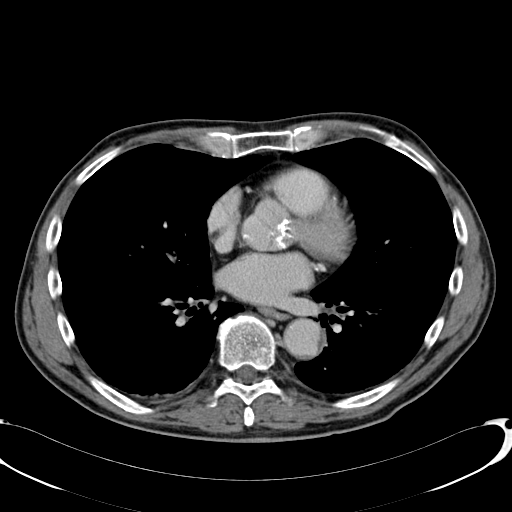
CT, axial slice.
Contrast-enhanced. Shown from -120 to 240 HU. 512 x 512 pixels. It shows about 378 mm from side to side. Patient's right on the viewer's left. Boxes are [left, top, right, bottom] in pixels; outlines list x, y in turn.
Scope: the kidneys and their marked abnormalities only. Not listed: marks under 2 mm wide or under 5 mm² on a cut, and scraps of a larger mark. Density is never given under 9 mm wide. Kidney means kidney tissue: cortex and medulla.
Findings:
No kidney is on this slice, which lies roughly 13 cm above the level of the kidneys.